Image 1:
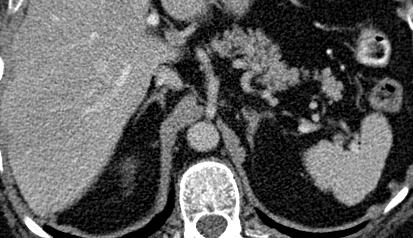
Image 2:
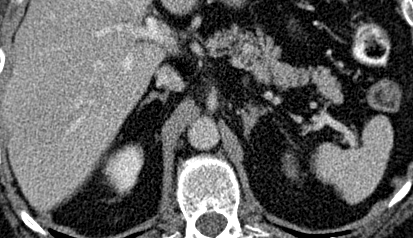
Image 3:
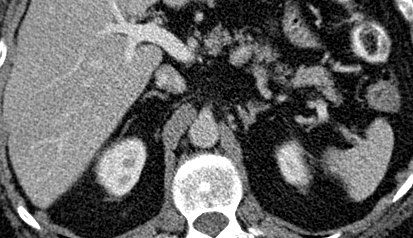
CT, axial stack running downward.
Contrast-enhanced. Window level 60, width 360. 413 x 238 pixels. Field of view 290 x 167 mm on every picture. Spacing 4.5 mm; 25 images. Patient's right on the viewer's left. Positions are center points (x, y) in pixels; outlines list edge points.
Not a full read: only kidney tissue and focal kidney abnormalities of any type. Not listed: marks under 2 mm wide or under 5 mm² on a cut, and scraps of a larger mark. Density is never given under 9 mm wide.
The left kidney comes into view on image 2. The right kidney comes into view on image 2. Image 2: right kidney center (123, 169) and left kidney center (291, 165). Images 1 to 3: no lesion recorded.
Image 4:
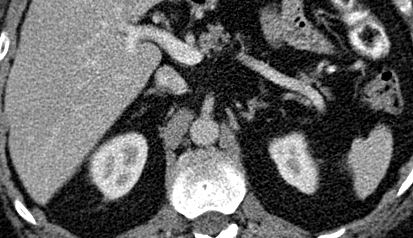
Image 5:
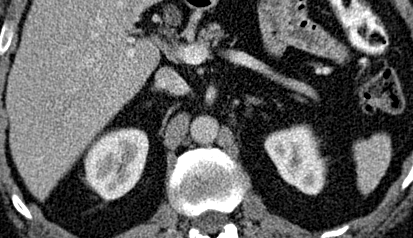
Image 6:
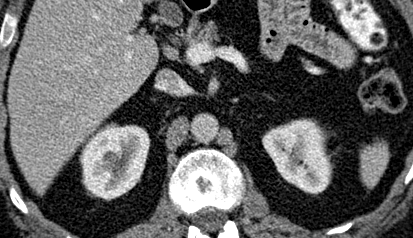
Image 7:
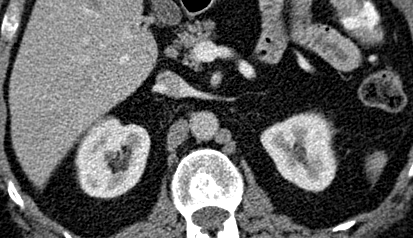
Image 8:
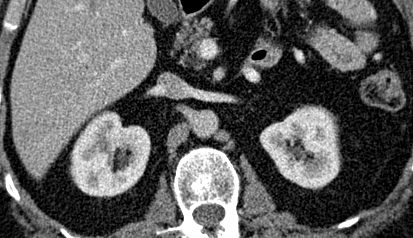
Image 4: right kidney center (119, 166) and left kidney center (293, 164).
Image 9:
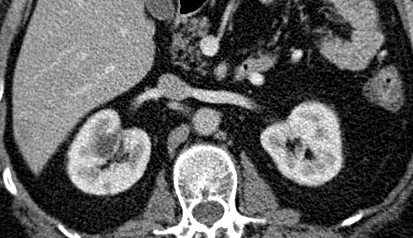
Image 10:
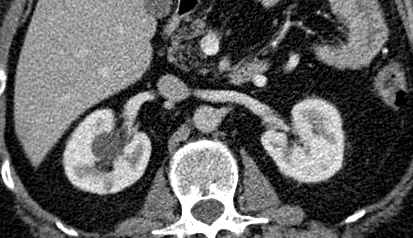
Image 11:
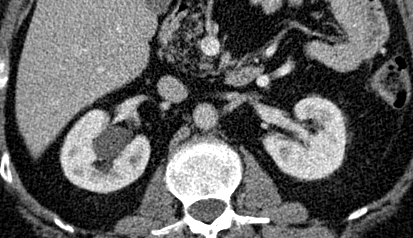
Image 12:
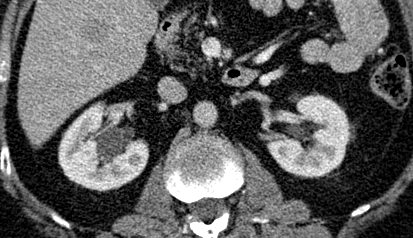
Image 9: right kidney center (109, 152) and left kidney center (301, 143). Lesion of the right kidney, posterior part, at the junction of the middle third and upper third, 7 x 6 mm, on images 9 to 10, widest on image 10 at center (108, 186).
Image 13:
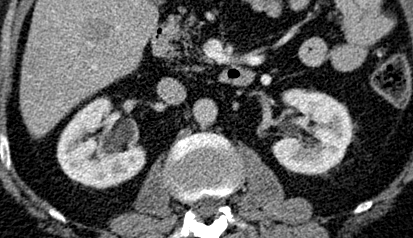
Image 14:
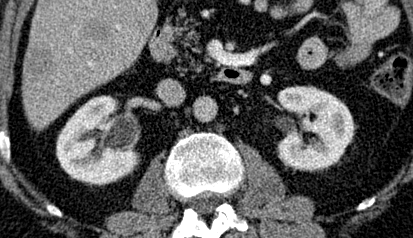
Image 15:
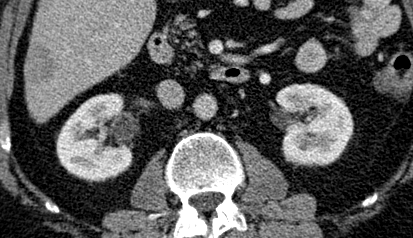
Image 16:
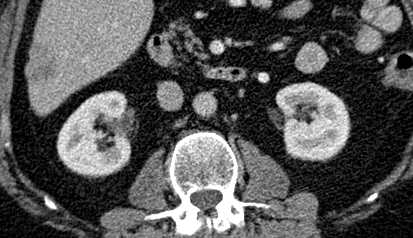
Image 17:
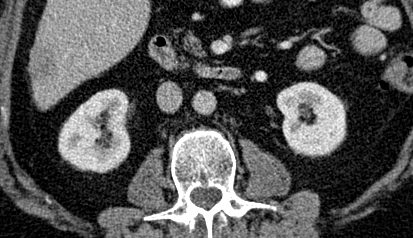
On image 14, right kidney center (98, 140) and left kidney center (315, 128). Images 13 to 17: no lesion recorded.
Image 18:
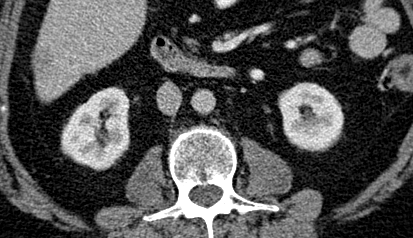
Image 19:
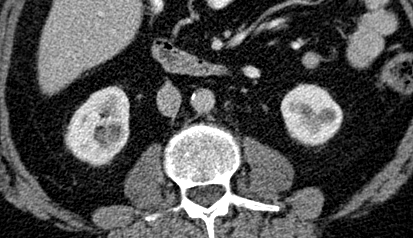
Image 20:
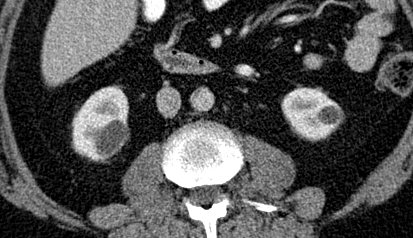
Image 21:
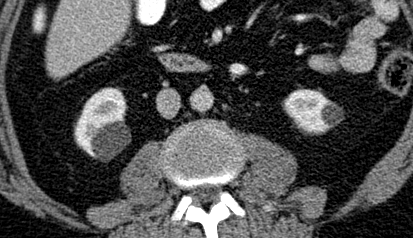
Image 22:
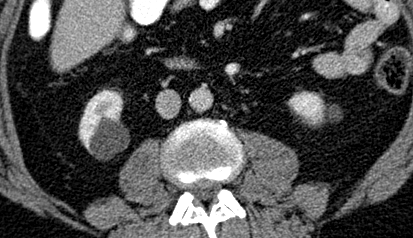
On image 22, right kidney outline (103, 91) (114, 91) (118, 94) (122, 103) (122, 109) (119, 115) (120, 121) (103, 116) (95, 129) (94, 135) (90, 139) (88, 147) (80, 136) (80, 124) (85, 116) (85, 111) (88, 103) (95, 95) and left kidney center (308, 108). 17 x 17 mm lesion of the left kidney, lateral lower third, on images 19 to 22, widest on image 21 at center (332, 114); attenuation near 5 HU, near water density, hypodense to the adjacent parenchyma (160 HU). A lesion on the right continues beyond image 22. Left kidney: last seen on image 22.
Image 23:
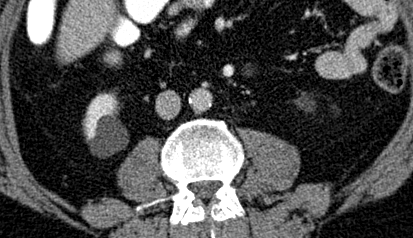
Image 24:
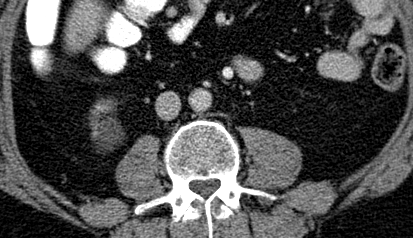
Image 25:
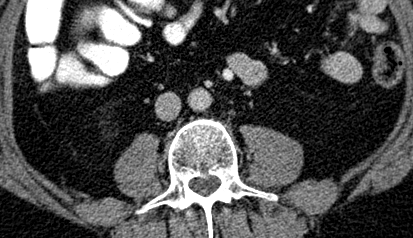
The right kidney has a lesion of 32 x 31 mm, posterior lower third, on images 19 to 24, widest on image 22 at center (109, 138); mean about 10 HU, near water density, hypodense to the adjacent parenchyma (155 HU). Right kidney: last seen on image 24.
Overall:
The right kidney measures about 12 cm from pole to pole (tissue volume about 160 mL), with two marked lesions.
Left kidney: about 11 cm long, about 150 mL of kidney tissue, one marked lesion.